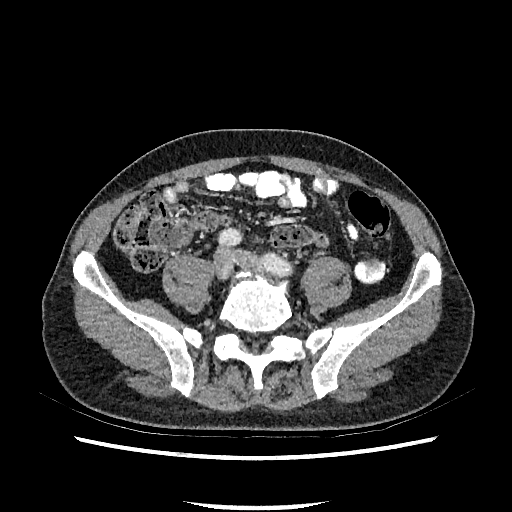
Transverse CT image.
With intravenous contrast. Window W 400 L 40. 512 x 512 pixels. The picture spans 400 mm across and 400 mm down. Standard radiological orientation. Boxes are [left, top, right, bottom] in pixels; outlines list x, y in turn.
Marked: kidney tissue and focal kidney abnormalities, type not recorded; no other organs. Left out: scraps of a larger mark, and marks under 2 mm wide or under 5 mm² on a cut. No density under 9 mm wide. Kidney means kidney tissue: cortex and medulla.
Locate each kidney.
No kidney is on this slice, which lies about 7 cm below the level of the kidneys.
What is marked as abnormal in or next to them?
None.